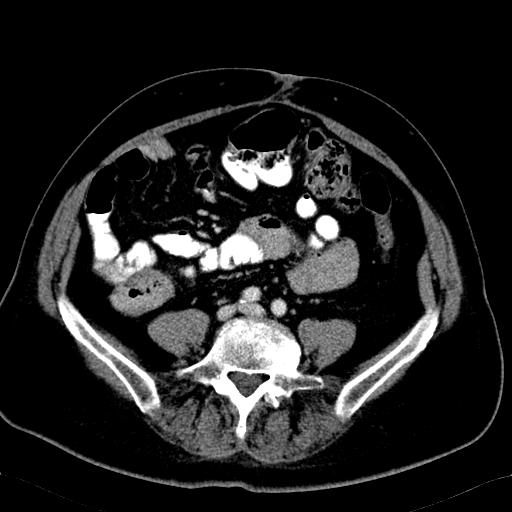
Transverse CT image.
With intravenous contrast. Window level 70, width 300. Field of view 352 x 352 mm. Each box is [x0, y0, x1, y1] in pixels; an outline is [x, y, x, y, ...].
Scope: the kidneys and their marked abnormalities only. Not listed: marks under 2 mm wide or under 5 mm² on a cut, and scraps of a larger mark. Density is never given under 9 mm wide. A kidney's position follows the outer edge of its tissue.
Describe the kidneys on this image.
This slice is about 3 cm below the level of the kidney and shows no kidney.